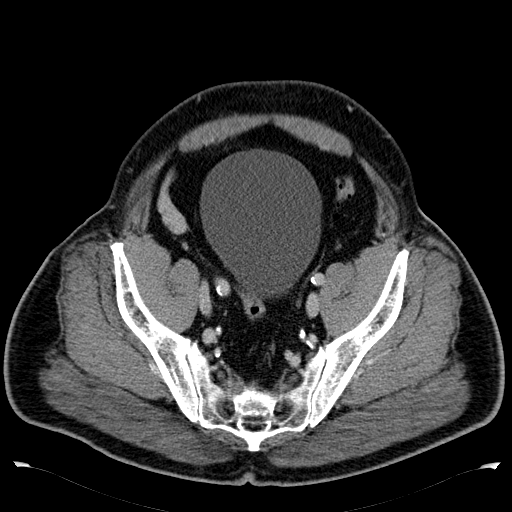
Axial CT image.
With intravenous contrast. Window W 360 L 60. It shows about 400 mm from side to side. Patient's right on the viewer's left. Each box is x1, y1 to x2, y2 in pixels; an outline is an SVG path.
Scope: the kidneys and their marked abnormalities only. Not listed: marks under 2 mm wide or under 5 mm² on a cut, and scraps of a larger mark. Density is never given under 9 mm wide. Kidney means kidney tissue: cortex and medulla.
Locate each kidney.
The slice lies below the level of the kidneys, by about 11 cm; no kidney tissue is cut.
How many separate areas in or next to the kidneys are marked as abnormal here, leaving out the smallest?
None.